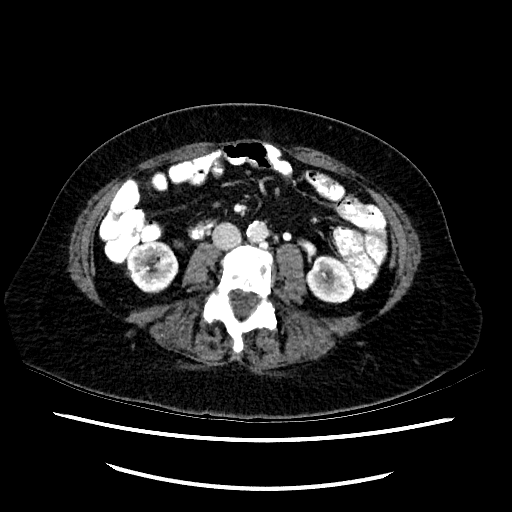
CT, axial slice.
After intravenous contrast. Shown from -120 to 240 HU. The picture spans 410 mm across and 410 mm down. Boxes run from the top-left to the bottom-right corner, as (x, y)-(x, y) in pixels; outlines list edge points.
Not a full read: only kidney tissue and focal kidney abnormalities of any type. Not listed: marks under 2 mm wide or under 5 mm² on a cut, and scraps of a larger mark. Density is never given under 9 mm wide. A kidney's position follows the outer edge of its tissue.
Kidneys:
The right renal parenchyma is at (126, 239)-(180, 295); the slice crosses its lower third. Left kidney (305, 254)-(356, 305); the slice crosses its lower third.
The right kidney has a focal lesion of 0.9 x 0.5 cm, lateral part, at (125, 268)-(133, 281).
No focal abnormality is marked in the left kidney on this image.